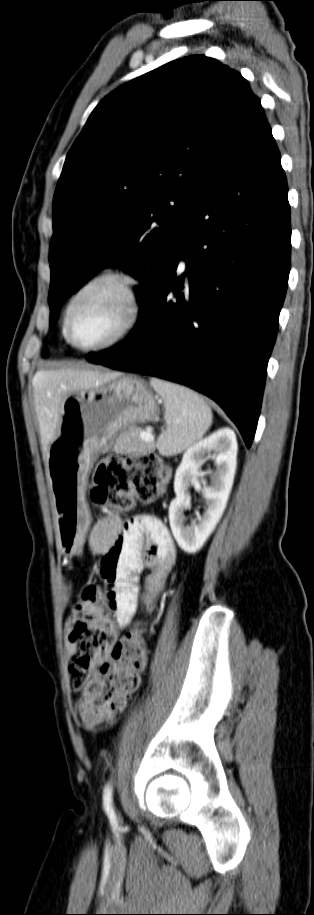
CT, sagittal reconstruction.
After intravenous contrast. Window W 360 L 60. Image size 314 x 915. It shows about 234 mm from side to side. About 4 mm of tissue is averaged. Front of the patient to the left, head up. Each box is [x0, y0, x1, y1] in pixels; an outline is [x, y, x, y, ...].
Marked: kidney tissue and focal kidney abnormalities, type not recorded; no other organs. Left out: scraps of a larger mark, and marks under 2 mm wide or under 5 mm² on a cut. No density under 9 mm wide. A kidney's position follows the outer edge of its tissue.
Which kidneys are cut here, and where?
Left kidney tissue: [166, 425, 239, 556].
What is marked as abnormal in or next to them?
No focal abnormality is marked in the left kidney on this image.